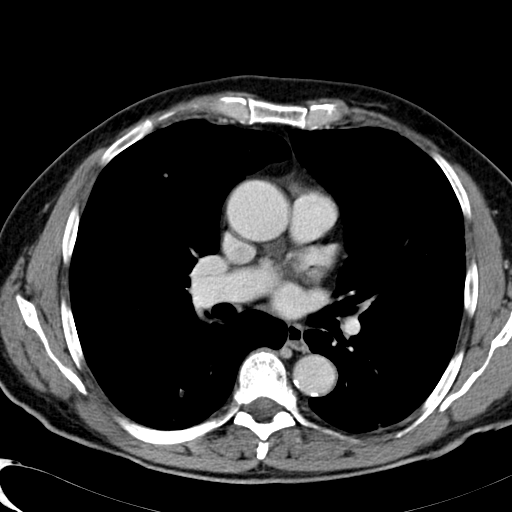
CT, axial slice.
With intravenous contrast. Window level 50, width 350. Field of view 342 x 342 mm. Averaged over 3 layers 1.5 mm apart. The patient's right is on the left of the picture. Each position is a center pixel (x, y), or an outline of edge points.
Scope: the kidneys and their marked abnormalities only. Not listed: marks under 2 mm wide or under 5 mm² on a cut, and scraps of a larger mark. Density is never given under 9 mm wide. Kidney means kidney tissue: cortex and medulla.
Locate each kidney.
No kidney is on this slice, which lies roughly 14 cm above the level of the kidneys.
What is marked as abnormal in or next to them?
None.